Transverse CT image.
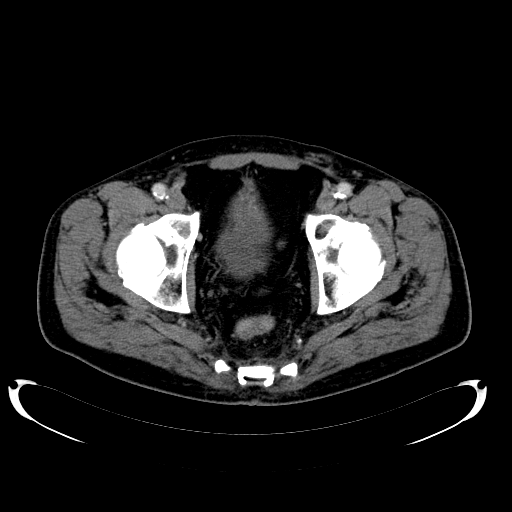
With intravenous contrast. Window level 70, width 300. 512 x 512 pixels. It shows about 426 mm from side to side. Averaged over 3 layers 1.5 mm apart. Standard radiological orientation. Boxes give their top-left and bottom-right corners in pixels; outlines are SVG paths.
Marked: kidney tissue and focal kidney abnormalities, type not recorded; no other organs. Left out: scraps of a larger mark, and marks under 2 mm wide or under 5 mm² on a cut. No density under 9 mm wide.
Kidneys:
No kidney is on this slice, which lies about 14 cm below the level of the kidneys.